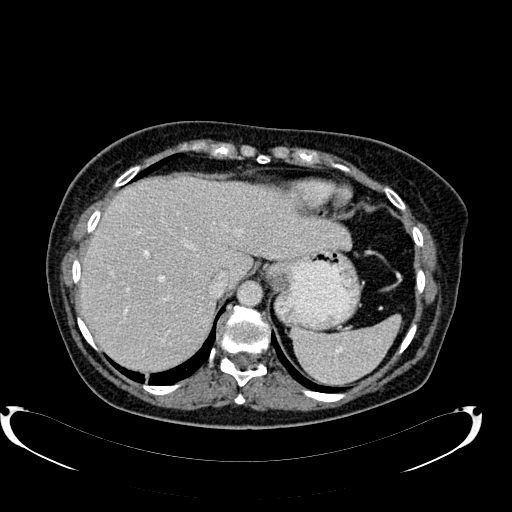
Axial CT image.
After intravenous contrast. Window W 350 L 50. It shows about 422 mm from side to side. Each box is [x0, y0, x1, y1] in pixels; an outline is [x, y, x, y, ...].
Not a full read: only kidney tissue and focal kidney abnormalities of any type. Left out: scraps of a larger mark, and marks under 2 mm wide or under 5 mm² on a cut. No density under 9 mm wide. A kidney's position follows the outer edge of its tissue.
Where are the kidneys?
No kidney is on this slice, which lies roughly 3 cm above the level of the kidneys.
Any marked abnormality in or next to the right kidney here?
No.
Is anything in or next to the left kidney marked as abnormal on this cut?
No.